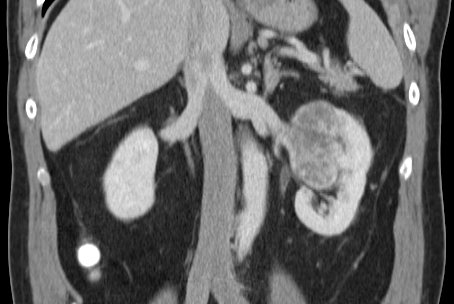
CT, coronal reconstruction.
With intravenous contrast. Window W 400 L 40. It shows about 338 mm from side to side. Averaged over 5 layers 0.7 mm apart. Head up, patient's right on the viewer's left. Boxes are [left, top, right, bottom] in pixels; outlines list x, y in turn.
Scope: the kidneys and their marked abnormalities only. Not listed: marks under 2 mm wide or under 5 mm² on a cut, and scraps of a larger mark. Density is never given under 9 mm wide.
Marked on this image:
Right kidney [102, 125, 160, 222]. Left kidney tissue: outline [342, 111, 348, 111, 350, 113, 368, 137, 372, 147, 371, 165, 368, 170, 364, 192, 360, 205, 355, 212, 354, 217, 347, 229, 339, 236, 321, 236, 309, 229, 300, 220, 295, 210, 296, 194, 299, 189, 303, 188, 300, 187, 290, 163, 292, 162, 297, 169, 299, 178, 308, 185, 307, 188, 314, 194, 312, 208, 314, 210, 318, 210, 320, 206, 332, 205, 333, 205, 331, 203, 336, 196, 338, 190, 335, 186, 335, 182, 342, 169, 337, 159, 345, 154, 345, 142, 343, 138, 346, 136, 343, 133, 347, 131, 357, 130, 355, 129, 347, 129, 339, 126, 344, 120, 340, 113].
- Lesion of the left kidney, medial part, 67 mm, outline [321, 99, 336, 107, 341, 113, 345, 120, 339, 125, 340, 126, 357, 131, 348, 131, 342, 134, 347, 137, 344, 138, 346, 146, 345, 155, 337, 160, 342, 168, 335, 183, 335, 187, 318, 190, 308, 187, 299, 178, 296, 169, 290, 161, 288, 154, 282, 144, 287, 142, 285, 138, 288, 136, 288, 131, 292, 122, 292, 116, 295, 112, 301, 105, 312, 103]; mean about 80 HU, darker than the nearby kidney tissue (about 140 HU).
No focal abnormality is marked in the right kidney on this image.